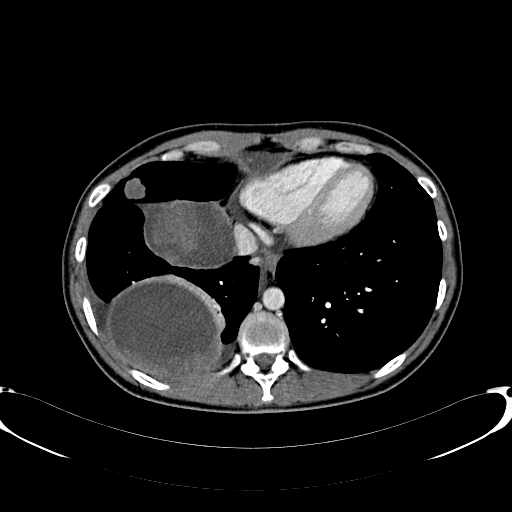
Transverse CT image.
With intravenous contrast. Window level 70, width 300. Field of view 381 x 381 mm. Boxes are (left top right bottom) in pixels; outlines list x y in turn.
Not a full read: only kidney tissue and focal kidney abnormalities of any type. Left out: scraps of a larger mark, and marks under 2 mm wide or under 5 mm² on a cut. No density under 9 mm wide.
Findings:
No kidney is on this slice, which lies roughly 5 cm above the level of the kidneys.